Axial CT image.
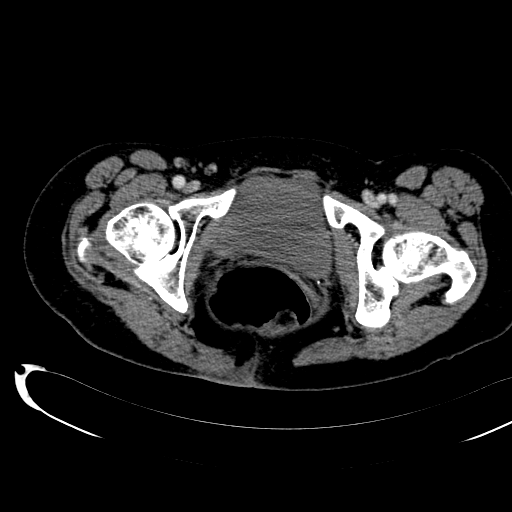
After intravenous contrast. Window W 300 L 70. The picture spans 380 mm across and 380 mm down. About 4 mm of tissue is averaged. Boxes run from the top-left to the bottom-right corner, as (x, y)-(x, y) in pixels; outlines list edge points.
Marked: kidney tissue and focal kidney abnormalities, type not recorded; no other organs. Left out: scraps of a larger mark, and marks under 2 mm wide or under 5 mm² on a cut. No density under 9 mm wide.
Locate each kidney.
No kidney is on this slice, which lies roughly 21 cm below the level of the kidneys.
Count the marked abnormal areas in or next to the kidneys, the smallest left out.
None.